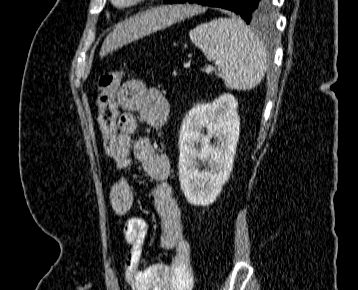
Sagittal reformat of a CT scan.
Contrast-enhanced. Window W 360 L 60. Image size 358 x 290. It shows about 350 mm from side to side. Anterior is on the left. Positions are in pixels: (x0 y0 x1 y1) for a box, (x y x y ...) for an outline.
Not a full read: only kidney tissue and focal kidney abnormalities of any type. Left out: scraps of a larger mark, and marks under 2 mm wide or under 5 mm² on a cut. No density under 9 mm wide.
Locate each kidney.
Left kidney tissue: (176 93 241 208).
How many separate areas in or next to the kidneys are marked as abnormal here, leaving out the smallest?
None.
No abnormality is recorded in the left kidney on this cut.